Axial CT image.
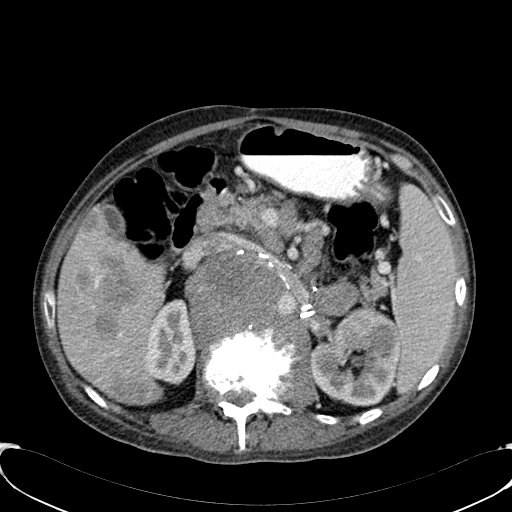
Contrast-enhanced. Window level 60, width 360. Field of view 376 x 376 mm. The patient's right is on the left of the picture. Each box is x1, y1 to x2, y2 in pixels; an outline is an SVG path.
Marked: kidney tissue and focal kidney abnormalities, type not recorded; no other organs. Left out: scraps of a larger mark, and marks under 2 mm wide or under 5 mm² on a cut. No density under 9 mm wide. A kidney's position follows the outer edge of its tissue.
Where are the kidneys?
Right kidney tissue: outline M173 301H184L186 305L187 318L190 325L195 348V363L188 375L178 384H172L163 379L156 378L151 374L147 366V350L149 345V337L153 325L160 311Z, at the level of its upper third. Left kidney tissue: outline M357 310H373L386 317L398 331V339L400 341L398 364L396 365V369L394 371L393 382L391 383L387 392L381 399L373 405H353L351 404V402L343 401L333 397L324 391L317 383L312 371L311 355L313 353V350L315 352L323 344H328L331 342L340 324L350 314Z.
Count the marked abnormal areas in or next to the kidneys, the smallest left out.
None.
No focal abnormality is marked in either kidney on this image.